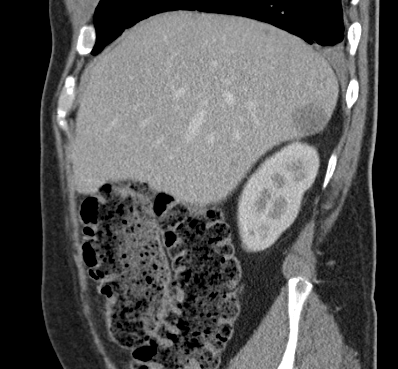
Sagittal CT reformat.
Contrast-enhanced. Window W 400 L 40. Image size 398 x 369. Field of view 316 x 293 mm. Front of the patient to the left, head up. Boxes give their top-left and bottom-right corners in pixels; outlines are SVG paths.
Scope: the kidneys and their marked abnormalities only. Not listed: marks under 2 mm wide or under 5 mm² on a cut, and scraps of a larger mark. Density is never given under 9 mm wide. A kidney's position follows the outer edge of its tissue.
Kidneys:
The right renal parenchyma is at x1=235 y1=142 x2=321 y2=253.
[{"finding": "focal abnormality", "kidney": "right", "notes": "smaller than 5 mm in this plane", "location": "x1=247 y1=231 x2=255 y2=236"}]